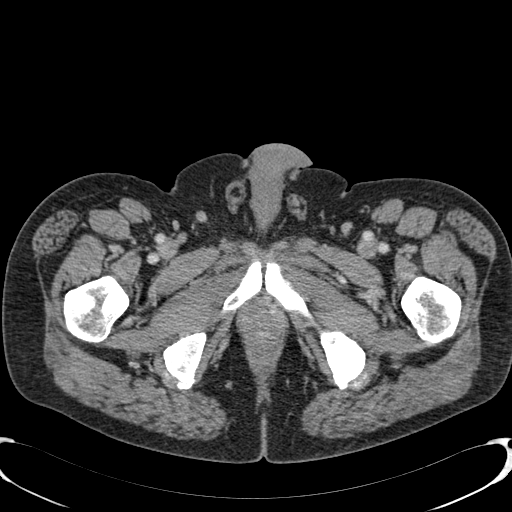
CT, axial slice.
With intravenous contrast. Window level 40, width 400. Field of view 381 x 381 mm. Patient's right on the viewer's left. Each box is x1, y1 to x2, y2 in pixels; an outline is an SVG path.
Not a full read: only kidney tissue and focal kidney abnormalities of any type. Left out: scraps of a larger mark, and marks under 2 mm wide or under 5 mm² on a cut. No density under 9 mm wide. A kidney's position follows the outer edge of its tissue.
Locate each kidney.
This slice is roughly 22 cm below the level of the kidneys and shows no kidney.
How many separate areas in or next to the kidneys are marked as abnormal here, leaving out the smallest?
None.